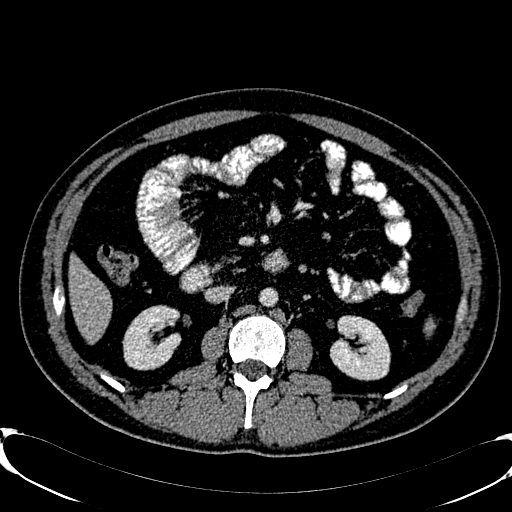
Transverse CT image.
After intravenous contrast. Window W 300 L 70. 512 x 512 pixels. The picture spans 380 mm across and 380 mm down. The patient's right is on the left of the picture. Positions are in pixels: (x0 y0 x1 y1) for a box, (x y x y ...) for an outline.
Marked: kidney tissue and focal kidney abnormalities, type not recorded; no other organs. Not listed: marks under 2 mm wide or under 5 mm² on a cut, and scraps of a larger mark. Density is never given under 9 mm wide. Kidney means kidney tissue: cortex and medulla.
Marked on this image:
The right renal parenchyma is at (121 304 184 371). The left renal parenchyma is at (329 313 392 382).
No focal abnormality is marked in either kidney on this image.